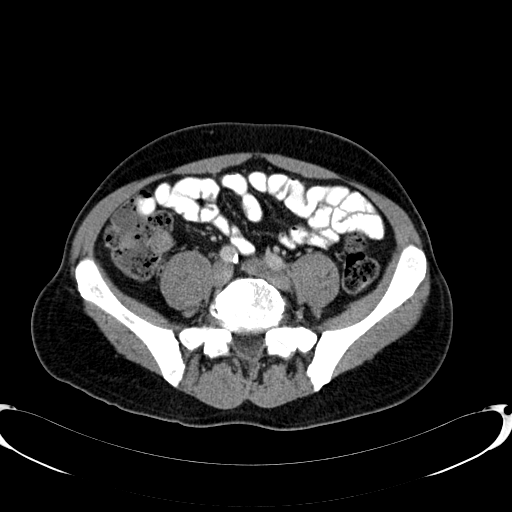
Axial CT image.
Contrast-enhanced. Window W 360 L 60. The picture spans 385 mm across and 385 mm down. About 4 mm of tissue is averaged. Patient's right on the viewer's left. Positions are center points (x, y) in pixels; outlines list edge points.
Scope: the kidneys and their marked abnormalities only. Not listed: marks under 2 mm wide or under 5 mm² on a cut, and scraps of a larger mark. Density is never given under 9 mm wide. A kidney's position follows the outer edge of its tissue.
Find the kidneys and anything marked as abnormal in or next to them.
No kidney is on this slice, which lies roughly 4 cm below the level of the kidneys.